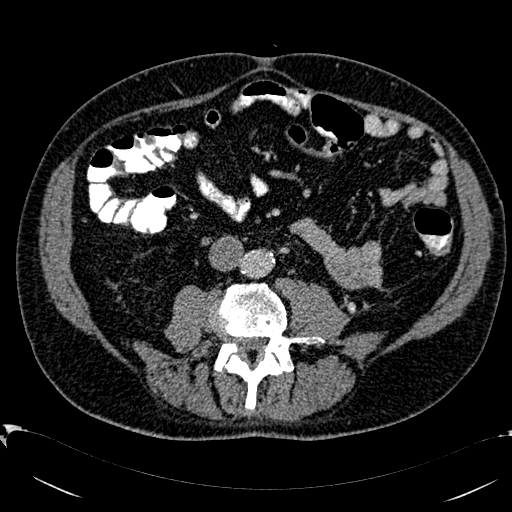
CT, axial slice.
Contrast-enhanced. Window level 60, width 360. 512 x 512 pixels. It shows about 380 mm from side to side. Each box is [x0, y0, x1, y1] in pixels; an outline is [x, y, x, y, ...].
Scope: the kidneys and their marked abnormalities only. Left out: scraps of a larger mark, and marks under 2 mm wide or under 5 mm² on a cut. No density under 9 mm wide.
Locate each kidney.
This slice is less than 3 cm below the level of the kidney and shows no kidney.
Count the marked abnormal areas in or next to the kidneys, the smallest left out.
None.